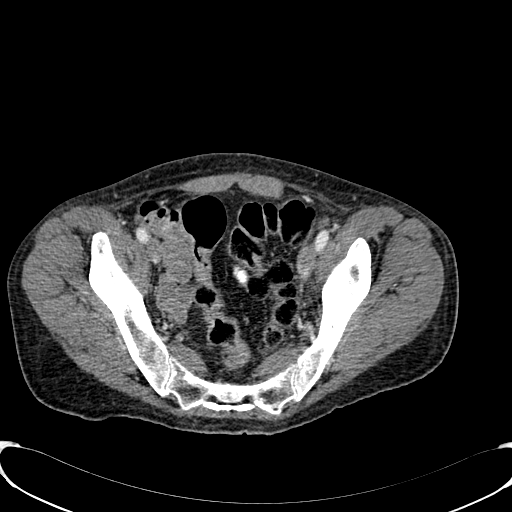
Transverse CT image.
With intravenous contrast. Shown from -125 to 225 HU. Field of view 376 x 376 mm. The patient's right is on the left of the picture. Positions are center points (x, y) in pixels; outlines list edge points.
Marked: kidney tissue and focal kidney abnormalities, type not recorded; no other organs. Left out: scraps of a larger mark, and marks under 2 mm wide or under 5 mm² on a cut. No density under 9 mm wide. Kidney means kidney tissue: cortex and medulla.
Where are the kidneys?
No kidney is on this slice, which lies about 12 cm below the level of the kidneys.
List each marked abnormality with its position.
None.